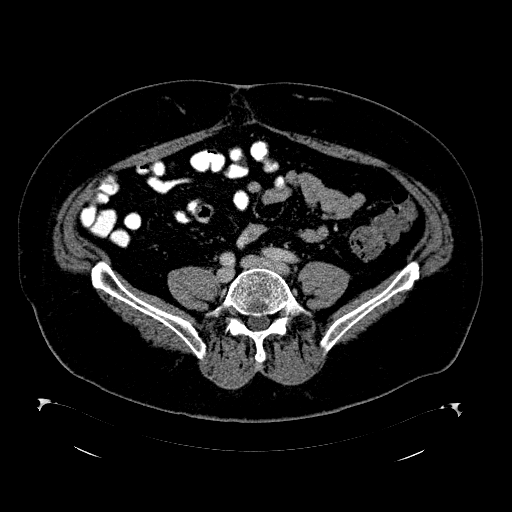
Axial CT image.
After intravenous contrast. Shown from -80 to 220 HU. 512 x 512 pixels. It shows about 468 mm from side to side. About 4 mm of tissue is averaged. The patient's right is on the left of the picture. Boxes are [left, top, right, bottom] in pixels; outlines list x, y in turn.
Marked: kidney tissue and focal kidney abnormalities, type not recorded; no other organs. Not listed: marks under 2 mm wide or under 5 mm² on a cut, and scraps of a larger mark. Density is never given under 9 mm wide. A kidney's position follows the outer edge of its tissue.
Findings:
No kidney is on this slice, which lies about 7 cm below the level of the kidneys.